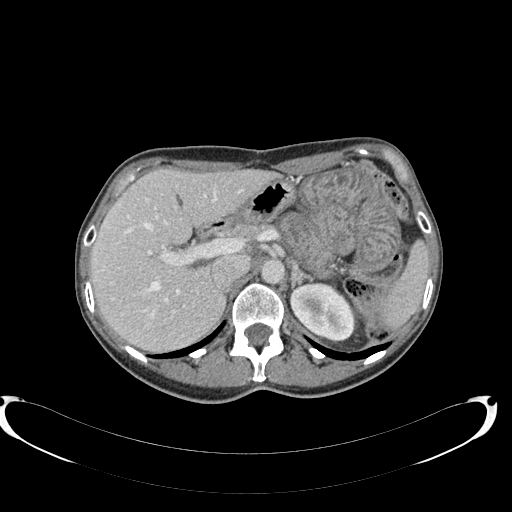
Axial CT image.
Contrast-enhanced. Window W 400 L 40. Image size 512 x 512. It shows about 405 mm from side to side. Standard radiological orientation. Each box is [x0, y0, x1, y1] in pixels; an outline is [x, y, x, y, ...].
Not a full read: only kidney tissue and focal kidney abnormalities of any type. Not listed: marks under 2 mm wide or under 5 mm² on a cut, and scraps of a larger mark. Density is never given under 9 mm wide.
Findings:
No right kidney on this image. Left kidney [289, 282, 355, 343], at the level of its upper third.
No focal abnormality is marked in the left kidney on this image.